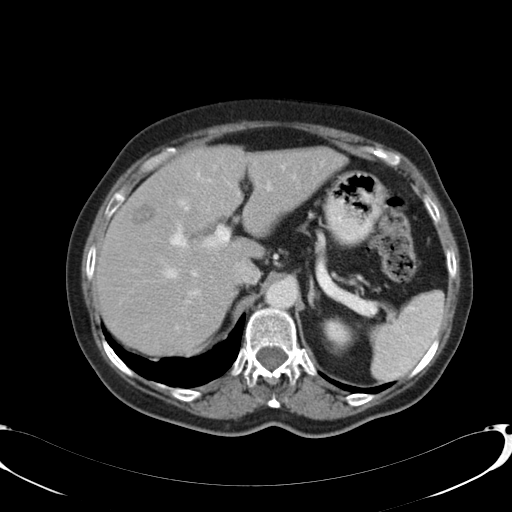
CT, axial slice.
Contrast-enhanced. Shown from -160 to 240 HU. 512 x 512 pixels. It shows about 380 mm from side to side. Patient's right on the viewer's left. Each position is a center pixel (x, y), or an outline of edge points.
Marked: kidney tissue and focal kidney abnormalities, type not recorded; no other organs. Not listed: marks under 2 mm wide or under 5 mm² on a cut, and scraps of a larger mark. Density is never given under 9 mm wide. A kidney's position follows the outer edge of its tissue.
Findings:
No right kidney on this image. Left kidney tissue: outline (331, 319) (335, 319) (336, 321) (340, 321) (342, 323) (344, 323) (346, 328) (349, 330) (349, 340) (344, 345) (334, 344) (332, 341) (330, 341) (327, 338) (325, 333) (325, 322) (330, 321); the slice crosses its upper pole.
The left kidney shows no marked lesion here.